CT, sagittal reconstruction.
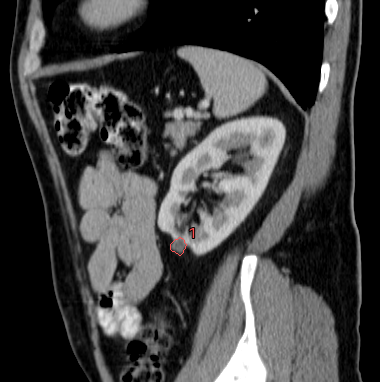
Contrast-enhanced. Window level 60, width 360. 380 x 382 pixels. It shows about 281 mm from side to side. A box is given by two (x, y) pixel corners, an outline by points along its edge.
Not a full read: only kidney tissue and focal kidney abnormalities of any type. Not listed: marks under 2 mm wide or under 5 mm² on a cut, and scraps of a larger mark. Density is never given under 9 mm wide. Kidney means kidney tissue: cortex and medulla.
Left kidney tissue: outline (256, 117) (273, 118) (282, 123) (286, 129) (286, 138) (283, 147) (273, 168) (267, 187) (260, 199) (241, 224) (221, 244) (202, 256) (195, 255) (192, 250) (185, 245) (181, 240) (173, 242) (172, 238) (168, 234) (163, 232) (158, 225) (158, 213) (171, 186) (173, 171) (181, 159) (189, 151) (193, 150) (200, 142) (205, 140) (220, 126) (237, 120).
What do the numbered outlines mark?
1. Focal lesion of the left kidney, anterior lower pole, 11 mm, average density 35 HU, lower than the kidney tissue beside it (about 90 HU).